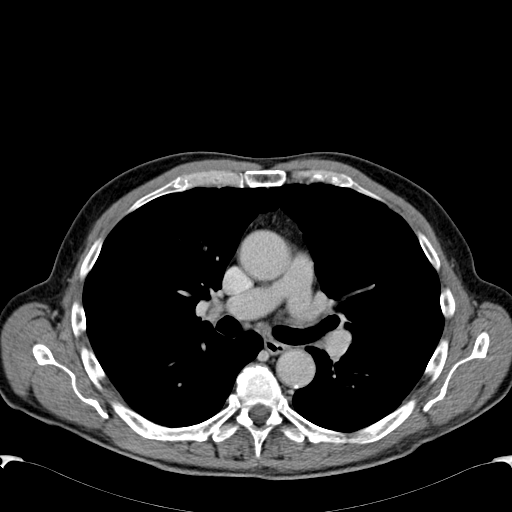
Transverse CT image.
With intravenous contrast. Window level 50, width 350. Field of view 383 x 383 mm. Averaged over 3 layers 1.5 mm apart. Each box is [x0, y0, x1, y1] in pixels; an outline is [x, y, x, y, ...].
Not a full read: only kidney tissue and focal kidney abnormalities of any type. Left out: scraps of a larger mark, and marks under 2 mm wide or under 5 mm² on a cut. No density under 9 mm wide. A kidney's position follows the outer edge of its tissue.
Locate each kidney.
No kidney is on this slice, which lies about 14 cm above the level of the kidneys.
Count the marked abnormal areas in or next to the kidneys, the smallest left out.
None.